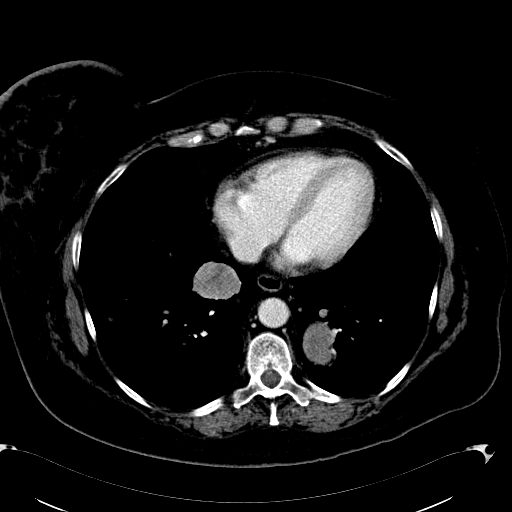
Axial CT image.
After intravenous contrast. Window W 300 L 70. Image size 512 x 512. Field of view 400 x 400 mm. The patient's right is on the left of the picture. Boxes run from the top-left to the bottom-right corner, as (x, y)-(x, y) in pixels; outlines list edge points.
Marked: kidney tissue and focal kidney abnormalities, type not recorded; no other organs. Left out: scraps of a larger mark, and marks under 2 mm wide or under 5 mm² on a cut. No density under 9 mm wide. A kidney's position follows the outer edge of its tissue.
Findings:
The slice lies above the level of the kidneys, by roughly 6 cm; no kidney tissue is cut.